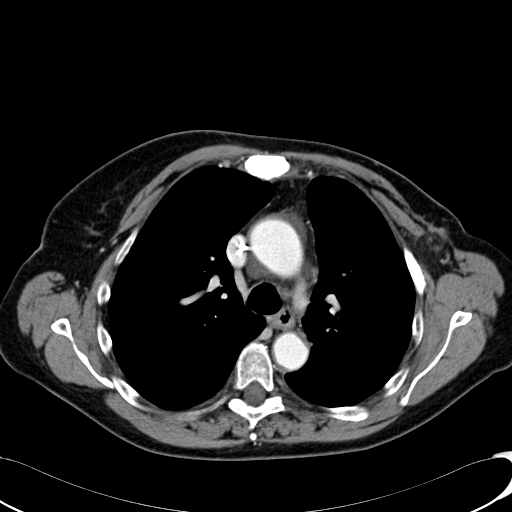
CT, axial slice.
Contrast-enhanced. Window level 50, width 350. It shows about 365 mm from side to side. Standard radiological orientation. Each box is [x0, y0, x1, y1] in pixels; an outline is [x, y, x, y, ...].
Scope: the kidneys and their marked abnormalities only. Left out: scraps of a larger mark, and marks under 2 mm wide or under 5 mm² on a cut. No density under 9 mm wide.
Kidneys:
The slice lies above the level of the kidneys, by about 15 cm; no kidney tissue is cut.